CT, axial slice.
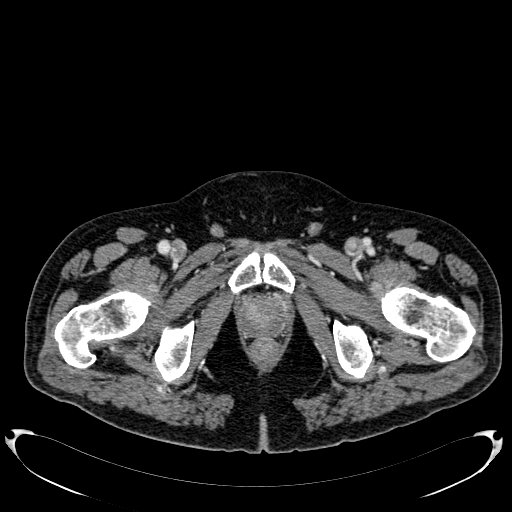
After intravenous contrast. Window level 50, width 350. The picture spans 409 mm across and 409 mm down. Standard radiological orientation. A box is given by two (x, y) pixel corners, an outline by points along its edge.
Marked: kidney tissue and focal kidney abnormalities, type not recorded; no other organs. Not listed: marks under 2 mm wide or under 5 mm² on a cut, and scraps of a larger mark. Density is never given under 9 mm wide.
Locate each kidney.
No kidney is on this slice, which lies roughly 21 cm below the level of the kidneys.
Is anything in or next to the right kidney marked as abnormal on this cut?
No.
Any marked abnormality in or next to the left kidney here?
No.